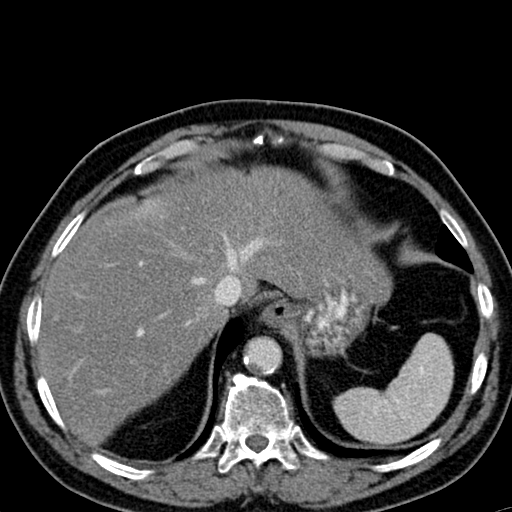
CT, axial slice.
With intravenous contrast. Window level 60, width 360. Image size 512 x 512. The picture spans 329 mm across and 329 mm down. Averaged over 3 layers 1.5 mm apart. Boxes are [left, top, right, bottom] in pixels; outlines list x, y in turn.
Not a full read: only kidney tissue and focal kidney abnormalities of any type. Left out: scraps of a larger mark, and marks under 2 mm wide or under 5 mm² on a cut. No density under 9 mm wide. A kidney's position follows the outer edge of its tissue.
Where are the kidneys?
This slice is less than 3 cm above the level of the kidneys and shows no kidney.
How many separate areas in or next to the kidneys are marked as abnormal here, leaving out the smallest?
None.